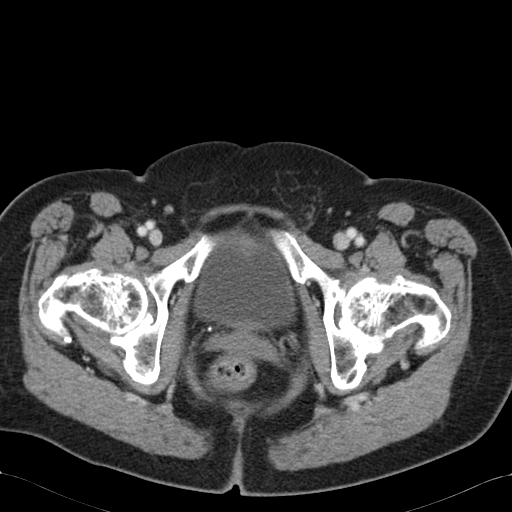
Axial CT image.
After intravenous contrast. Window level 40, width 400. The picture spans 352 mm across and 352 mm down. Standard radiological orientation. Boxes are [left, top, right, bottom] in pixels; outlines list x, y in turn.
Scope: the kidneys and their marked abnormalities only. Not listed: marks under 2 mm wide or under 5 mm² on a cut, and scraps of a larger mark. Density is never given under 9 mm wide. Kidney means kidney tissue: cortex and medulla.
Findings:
No kidney is on this slice, which lies roughly 17 cm below the level of the kidney.